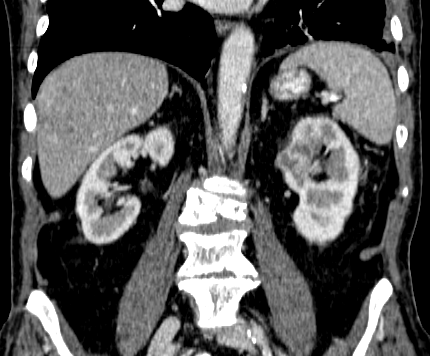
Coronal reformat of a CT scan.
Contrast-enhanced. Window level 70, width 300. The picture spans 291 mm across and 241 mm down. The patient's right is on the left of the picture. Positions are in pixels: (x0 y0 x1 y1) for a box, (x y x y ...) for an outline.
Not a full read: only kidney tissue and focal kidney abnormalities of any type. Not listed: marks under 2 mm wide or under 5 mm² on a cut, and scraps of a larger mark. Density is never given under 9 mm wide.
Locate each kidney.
Right kidney tissue: (74 124 176 248). Left kidney tissue: outline (304 117 327 117 333 120 344 133 351 147 356 153 356 156 360 164 356 187 356 195 354 198 352 210 343 225 342 232 331 241 327 241 323 246 320 246 315 241 309 241 308 238 300 232 296 226 296 223 294 221 294 211 299 204 300 196 293 192 291 187 286 183 280 169 287 168 287 172 294 172 295 171 293 169 299 168 301 164 310 164 315 160 312 157 310 157 311 148 315 146 328 145 327 144 292 144 289 148 286 148 288 139 294 130 297 122).
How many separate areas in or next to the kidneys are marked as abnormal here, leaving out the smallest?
One.
The left kidney has a focal lesion of 38 x 17 mm, medial part, outline (291 144 328 144 328 146 316 146 310 150 311 150 310 156 313 157 315 161 311 164 302 164 300 168 278 168 274 163 274 160 278 155 278 151 288 148); about 80 HU inside, similar to the adjacent parenchyma (95 HU).
The right kidney shows no marked focal lesion here.